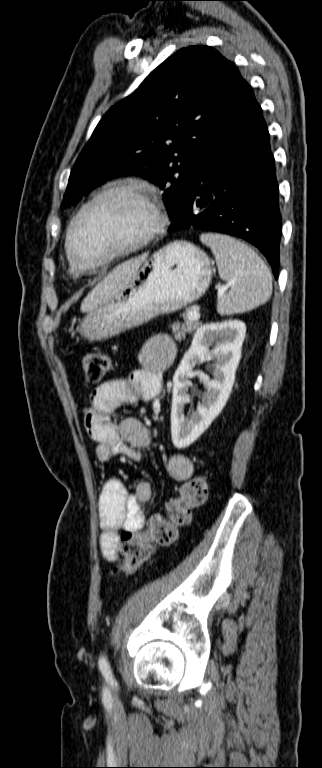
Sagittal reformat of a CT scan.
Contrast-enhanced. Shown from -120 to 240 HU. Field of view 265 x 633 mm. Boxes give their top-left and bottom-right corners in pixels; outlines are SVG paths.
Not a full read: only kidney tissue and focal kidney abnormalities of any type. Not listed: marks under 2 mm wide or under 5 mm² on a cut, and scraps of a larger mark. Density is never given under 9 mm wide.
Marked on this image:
The left renal parenchyma is at x1=169 y1=316 x2=247 y2=452.
The left kidney shows no marked focal lesion here.